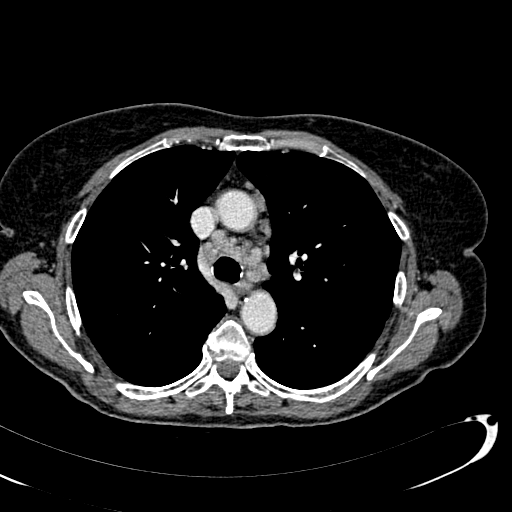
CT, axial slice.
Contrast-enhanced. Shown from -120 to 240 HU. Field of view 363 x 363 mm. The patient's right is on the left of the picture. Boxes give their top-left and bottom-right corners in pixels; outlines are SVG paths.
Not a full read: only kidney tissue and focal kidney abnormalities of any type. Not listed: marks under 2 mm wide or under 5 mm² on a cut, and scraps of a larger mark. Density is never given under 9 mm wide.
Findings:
The slice lies above the level of the kidneys, by about 18 cm; no kidney tissue is cut.